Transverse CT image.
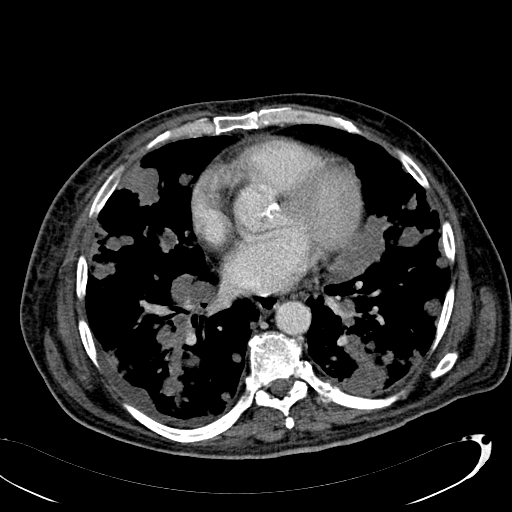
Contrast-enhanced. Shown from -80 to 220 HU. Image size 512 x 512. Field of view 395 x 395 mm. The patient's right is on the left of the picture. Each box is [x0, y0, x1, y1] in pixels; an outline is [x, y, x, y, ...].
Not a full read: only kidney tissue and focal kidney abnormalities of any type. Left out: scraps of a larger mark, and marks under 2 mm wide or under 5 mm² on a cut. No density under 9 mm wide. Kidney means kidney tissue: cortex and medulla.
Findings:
This slice is about 9 cm above the level of the kidneys and shows no kidney.